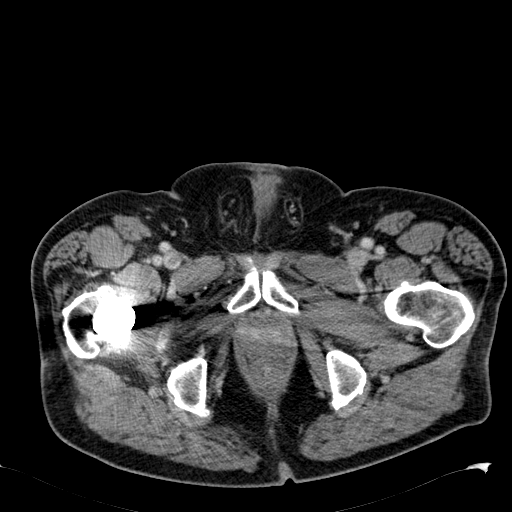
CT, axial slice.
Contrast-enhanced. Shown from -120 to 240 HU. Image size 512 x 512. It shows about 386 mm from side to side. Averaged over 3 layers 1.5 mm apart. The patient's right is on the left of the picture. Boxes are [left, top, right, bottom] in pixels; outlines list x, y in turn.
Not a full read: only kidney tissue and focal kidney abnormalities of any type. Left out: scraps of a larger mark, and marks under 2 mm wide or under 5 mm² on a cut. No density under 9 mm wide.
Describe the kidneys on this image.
No kidney is on this slice, which lies about 18 cm below the level of the kidney.